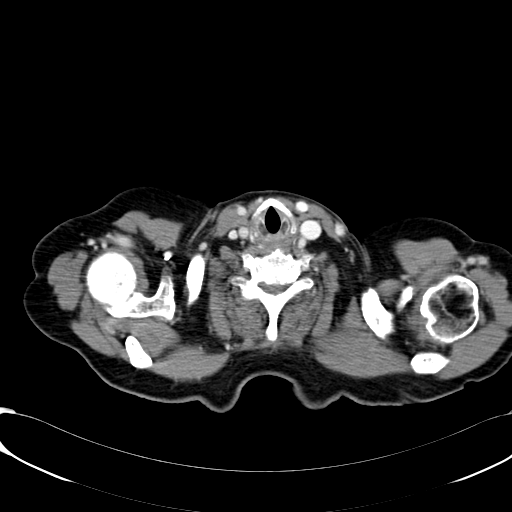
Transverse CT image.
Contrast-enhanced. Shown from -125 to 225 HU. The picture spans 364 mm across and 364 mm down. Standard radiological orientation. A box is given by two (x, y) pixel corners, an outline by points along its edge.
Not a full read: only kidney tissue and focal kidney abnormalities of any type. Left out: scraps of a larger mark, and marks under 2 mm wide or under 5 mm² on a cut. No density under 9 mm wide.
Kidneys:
The slice lies above the level of the kidneys, by roughly 30 cm; no kidney tissue is cut.